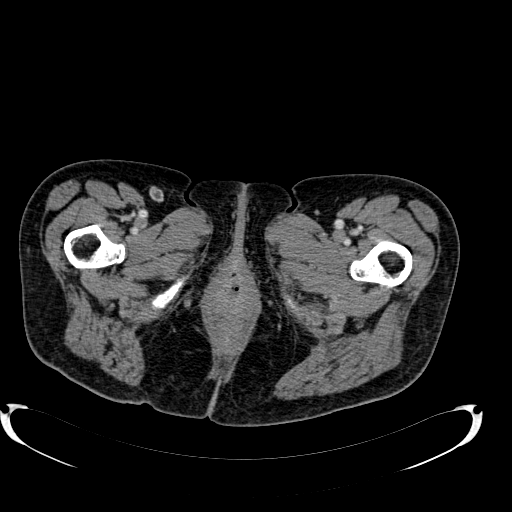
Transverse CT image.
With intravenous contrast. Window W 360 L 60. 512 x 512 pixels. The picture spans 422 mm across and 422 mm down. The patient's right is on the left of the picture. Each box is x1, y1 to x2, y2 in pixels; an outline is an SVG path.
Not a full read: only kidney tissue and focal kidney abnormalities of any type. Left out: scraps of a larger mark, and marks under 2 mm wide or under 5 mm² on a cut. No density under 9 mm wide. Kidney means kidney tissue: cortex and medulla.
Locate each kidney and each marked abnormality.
This slice is roughly 24 cm below the level of the kidneys and shows no kidney.